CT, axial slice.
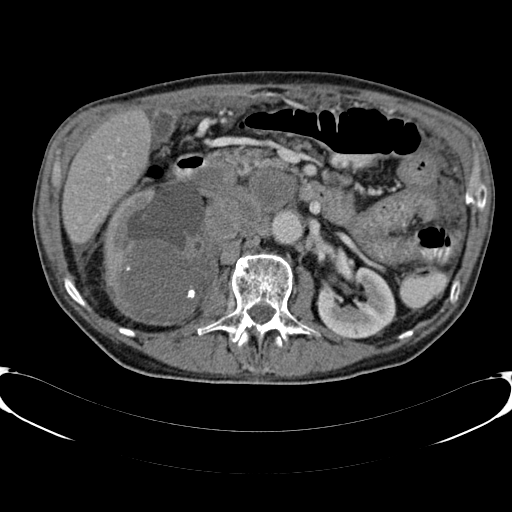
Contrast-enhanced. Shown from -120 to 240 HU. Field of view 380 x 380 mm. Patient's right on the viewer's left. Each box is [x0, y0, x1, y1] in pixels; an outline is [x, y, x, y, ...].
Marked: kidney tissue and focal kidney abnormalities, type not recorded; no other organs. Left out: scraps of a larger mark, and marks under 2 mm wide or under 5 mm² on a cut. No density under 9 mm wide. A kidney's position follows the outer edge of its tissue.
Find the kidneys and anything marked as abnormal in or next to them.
Right kidney tissue: outline [143, 190, 154, 190, 155, 195, 151, 204, 146, 209, 134, 216, 128, 223, 127, 235, 132, 238, 140, 240, 135, 243, 122, 259, 118, 275, 119, 288, 131, 312, 128, 313, 116, 302, 110, 289, 106, 270, 105, 233, 108, 228, 110, 219, 115, 213, 120, 203, 130, 195]. Left kidney tissue: outline [360, 268, 371, 269, 372, 271, 379, 274, 387, 282, 389, 287, 391, 288, 393, 298, 395, 299, 395, 318, 383, 330, 375, 335, 372, 335, 371, 337, 346, 338, 334, 333, 323, 323, 318, 311, 319, 292, 323, 288, 330, 288, 340, 299, 338, 300, 339, 305, 342, 307, 356, 307, 358, 302, 364, 302, 366, 299, 364, 288, 356, 282, 356, 272], cut through its mid portion.
[{"finding": "abnormality", "kidney": "right", "size": "75 x 67 mm", "density": "about 35 HU inside, lower than the kidney tissue beside it (about 60 HU), with spots above 300 HU", "location": "outline [147, 238, 157, 238, 171, 243, 180, 249, 190, 239, 199, 239, 204, 242, 210, 253, 212, 261, 212, 281, 210, 288, 203, 301, 198, 307, 186, 318, 175, 324, 152, 323, 138, 319, 131, 313, 119, 289, 118, 274, 122, 258, 134, 243]"}]